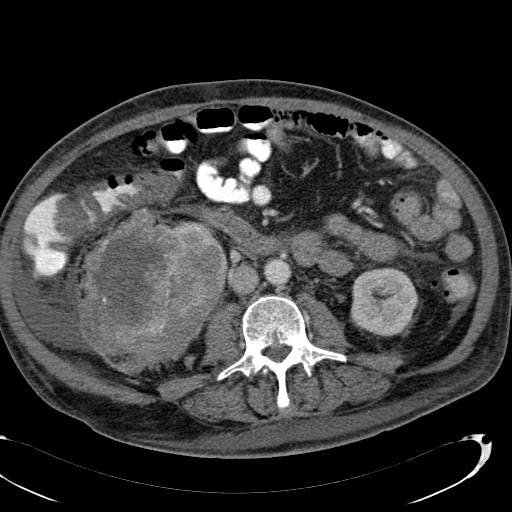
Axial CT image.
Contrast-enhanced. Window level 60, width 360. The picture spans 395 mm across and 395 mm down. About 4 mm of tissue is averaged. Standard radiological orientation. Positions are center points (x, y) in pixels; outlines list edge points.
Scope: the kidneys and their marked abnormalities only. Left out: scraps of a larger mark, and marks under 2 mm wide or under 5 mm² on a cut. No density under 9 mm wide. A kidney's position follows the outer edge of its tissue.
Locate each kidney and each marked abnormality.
Right kidney center (218, 248). Left kidney tissue: outline (385, 268) (393, 268) (394, 270) (406, 273) (410, 277) (413, 285) (415, 286) (417, 293) (417, 305) (415, 310) (413, 311) (410, 321) (401, 333) (395, 334) (394, 336) (380, 336) (379, 334) (369, 332) (366, 329) (359, 327) (355, 323) (353, 317) (351, 316) (351, 307) (353, 306) (353, 286) (355, 280) (363, 273) (369, 271) (384, 270), at the level of its lower pole.
130 x 104 mm focal abnormality of the right kidney, outline (143, 209) (148, 209) (156, 213) (157, 218) (154, 223) (155, 225) (163, 223) (168, 226) (178, 226) (185, 223) (196, 223) (206, 227) (223, 254) (226, 265) (226, 272) (223, 281) (222, 291) (218, 301) (211, 314) (205, 320) (200, 328) (196, 339) (187, 347) (184, 355) (172, 360) (163, 360) (154, 367) (150, 366) (143, 368) (139, 373) (126, 374) (112, 367) (91, 346) (82, 333) (78, 322) (78, 312) (81, 299) (85, 293) (84, 272) (86, 261) (94, 245) (105, 234) (116, 227) (124, 225) (136, 212); mean about 45 HU.
The left kidney shows no marked focal abnormality here.